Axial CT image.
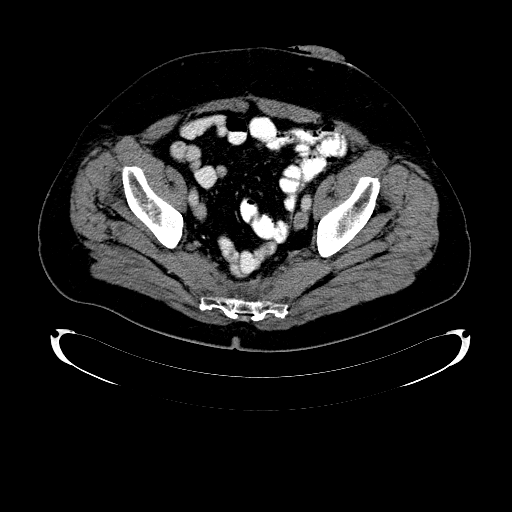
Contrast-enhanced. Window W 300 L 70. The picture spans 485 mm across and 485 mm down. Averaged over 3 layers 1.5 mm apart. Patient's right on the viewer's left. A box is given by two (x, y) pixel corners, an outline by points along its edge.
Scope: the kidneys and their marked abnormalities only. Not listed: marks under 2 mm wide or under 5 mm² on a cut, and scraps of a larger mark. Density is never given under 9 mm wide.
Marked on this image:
The slice lies below the level of the kidneys, by roughly 11 cm; no kidney tissue is cut.